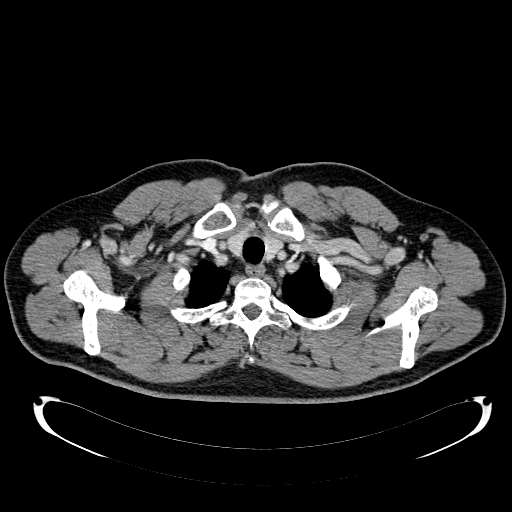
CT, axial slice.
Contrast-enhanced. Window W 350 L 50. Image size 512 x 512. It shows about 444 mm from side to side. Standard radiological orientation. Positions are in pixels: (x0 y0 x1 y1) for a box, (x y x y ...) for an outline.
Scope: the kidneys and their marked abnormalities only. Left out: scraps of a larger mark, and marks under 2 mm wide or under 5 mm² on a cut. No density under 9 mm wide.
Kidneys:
No kidney is on this slice, which lies about 28 cm above the level of the kidneys.